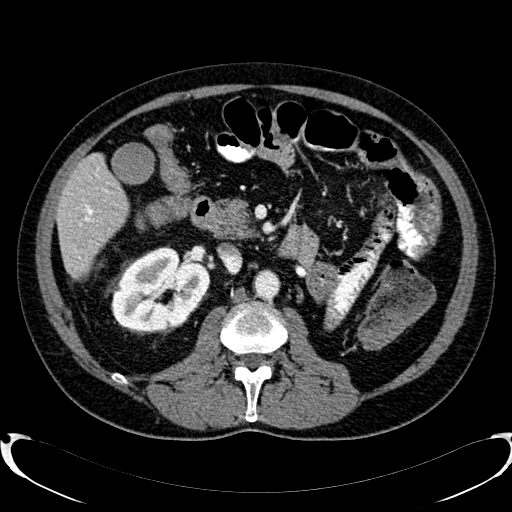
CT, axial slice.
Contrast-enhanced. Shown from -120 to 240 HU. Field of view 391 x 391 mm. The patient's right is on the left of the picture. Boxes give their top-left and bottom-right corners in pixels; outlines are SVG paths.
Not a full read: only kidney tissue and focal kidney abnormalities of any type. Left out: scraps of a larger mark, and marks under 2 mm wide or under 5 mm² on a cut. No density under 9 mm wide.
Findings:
Right kidney x1=111 y1=247 x2=212 y2=333. The left renal fossa holds no kidney.
Right renal lesion, at x1=165 y1=320 x2=172 y2=328; under 5 mm on this cut.